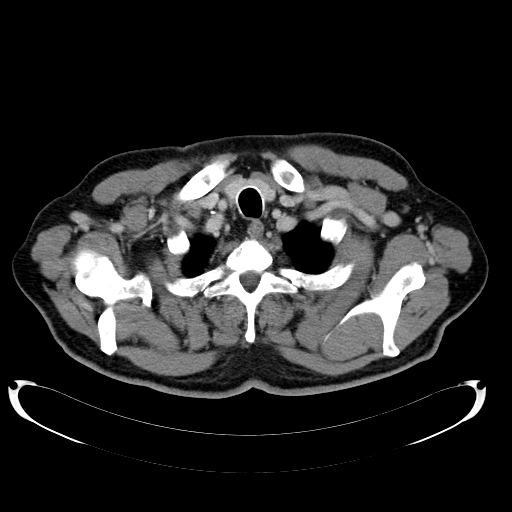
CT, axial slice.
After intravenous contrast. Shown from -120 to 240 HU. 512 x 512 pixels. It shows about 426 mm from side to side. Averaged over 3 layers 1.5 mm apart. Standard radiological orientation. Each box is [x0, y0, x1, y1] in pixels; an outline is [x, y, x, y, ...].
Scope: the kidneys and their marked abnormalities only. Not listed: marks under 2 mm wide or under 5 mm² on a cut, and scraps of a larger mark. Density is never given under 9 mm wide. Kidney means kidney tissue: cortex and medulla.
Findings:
The slice lies above the level of the kidneys, by about 26 cm; no kidney tissue is cut.